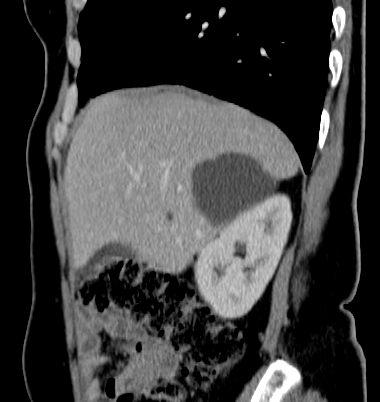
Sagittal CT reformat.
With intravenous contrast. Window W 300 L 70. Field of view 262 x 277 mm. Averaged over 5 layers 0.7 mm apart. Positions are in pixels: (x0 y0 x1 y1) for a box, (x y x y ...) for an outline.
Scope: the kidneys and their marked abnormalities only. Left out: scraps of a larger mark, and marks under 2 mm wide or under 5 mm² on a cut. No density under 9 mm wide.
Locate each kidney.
The right renal parenchyma is at (194 193 294 320).
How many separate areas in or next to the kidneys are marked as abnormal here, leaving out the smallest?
None.
No focal abnormality is marked in the right kidney on this image.